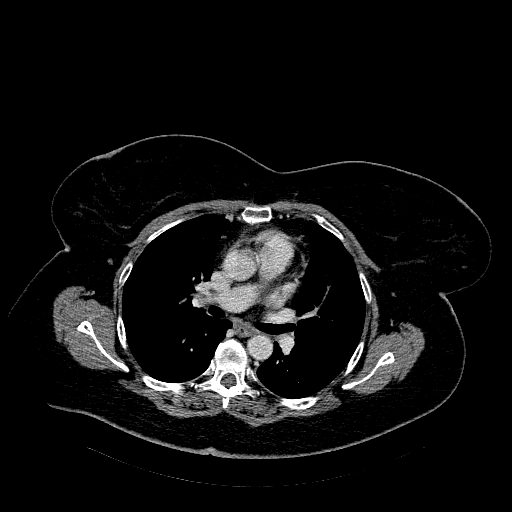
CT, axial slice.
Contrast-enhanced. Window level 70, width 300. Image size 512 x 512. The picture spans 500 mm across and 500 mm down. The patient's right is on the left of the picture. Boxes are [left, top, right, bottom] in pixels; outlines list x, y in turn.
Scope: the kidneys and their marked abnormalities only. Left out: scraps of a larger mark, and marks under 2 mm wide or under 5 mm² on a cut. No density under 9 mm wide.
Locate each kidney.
This slice is roughly 15 cm above the level of the kidneys and shows no kidney.
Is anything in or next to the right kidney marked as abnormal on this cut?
No.
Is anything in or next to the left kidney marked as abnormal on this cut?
No.